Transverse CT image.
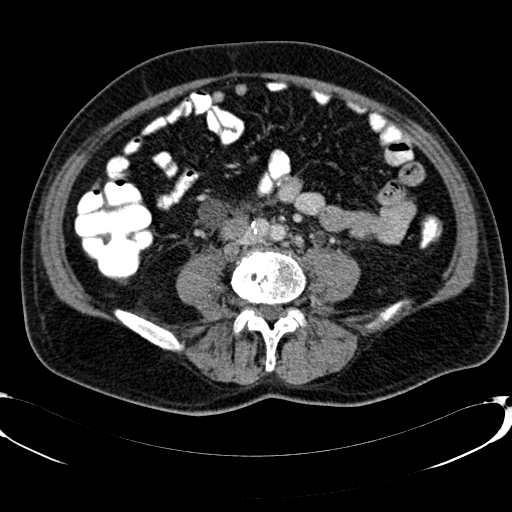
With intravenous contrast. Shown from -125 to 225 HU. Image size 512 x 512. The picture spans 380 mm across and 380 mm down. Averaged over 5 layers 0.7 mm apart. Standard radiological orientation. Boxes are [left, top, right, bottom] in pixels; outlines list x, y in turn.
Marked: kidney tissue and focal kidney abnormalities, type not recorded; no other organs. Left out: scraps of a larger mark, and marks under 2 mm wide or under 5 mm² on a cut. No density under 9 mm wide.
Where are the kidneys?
No kidney is on this slice, which lies less than 3 cm below the level of the kidneys.
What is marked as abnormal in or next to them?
None.